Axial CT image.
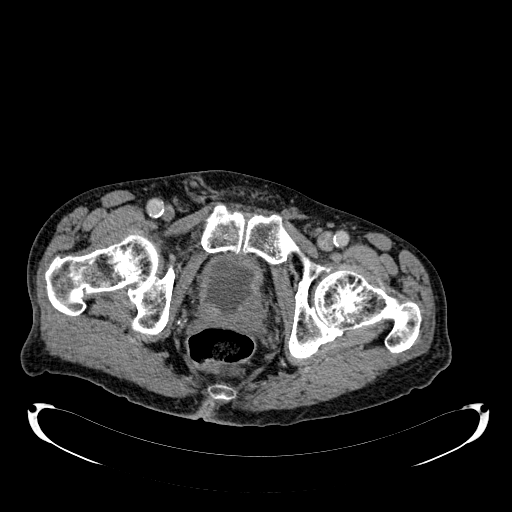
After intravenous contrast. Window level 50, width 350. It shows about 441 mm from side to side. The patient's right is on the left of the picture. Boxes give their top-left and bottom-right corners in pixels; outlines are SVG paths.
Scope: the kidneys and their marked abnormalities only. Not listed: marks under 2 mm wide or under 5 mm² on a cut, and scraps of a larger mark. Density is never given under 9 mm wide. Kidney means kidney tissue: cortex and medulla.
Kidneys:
The slice lies below the level of the kidneys, by roughly 15 cm; no kidney tissue is cut.